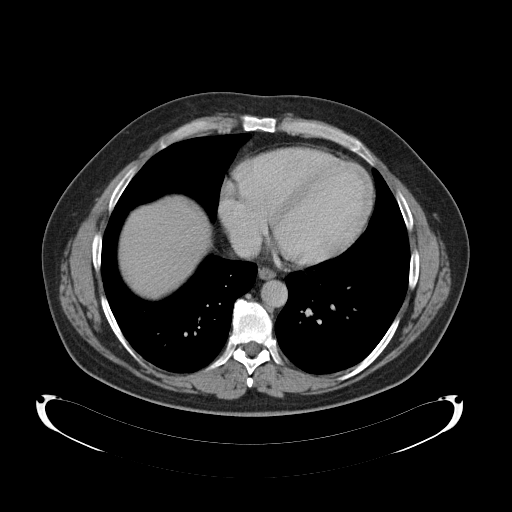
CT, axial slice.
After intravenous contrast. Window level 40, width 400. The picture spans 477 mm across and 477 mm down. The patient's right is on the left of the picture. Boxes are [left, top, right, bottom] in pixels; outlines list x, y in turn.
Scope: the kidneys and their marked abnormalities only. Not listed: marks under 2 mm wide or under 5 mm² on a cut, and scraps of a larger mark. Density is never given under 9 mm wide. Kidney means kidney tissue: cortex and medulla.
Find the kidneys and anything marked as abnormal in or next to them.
No kidney is on this slice, which lies about 9 cm above the level of the kidneys.